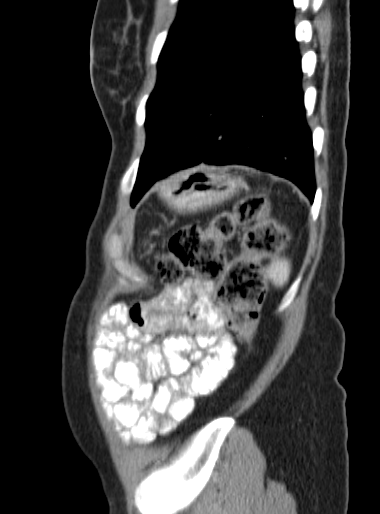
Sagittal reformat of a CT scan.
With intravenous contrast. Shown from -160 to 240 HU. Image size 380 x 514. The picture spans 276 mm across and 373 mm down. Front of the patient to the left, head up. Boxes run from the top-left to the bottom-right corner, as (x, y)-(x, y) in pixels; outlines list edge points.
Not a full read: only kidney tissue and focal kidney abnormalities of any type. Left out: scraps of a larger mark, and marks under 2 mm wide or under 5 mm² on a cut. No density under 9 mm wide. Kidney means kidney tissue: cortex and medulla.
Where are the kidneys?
Left kidney tissue: (264, 258)-(292, 288).
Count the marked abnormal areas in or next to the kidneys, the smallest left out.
None.
No focal abnormality is marked in the left kidney on this image.